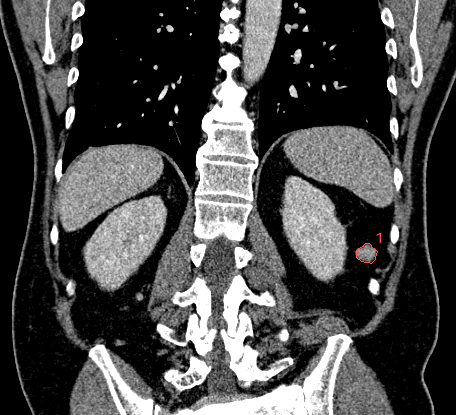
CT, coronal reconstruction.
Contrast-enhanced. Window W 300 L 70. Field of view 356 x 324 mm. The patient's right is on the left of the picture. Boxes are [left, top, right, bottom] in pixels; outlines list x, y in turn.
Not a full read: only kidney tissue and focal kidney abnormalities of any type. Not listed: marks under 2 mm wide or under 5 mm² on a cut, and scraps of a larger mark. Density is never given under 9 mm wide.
Right kidney tissue: outline [151, 197, 158, 198, 162, 202, 163, 207, 165, 209, 165, 221, 162, 233, 156, 241, 152, 251, 137, 269, 119, 286, 116, 288, 110, 288, 104, 281, 95, 279, 89, 273, 87, 260, 83, 252, 89, 244, 89, 240, 97, 228, 113, 211, 129, 202, 137, 202, 139, 200]. Left kidney tissue: outline [288, 177, 301, 178, 329, 198, 337, 213, 338, 220, 343, 225, 348, 234, 348, 252, 344, 260, 344, 266, 337, 277, 334, 279, 321, 280, 316, 277, 301, 261, 290, 243, 282, 218, 284, 190, 286, 180].
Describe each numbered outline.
1. Focal abnormality of the left kidney, lateral lower third, 14 mm, separate from the kidney tissue on this cut, joined to it elsewhere; attenuation near 90 HU.